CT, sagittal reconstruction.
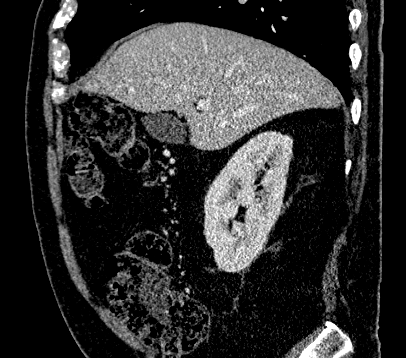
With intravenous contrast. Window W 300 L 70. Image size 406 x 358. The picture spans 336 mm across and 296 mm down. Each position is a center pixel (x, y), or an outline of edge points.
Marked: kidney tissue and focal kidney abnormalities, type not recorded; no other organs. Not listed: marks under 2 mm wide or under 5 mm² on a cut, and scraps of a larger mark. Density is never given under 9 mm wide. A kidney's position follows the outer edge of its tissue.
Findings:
Right kidney tissue: outline (265, 132) (279, 132) (285, 134) (289, 136) (291, 141) (293, 142) (287, 173) (287, 183) (285, 185) (285, 192) (280, 208) (280, 213) (257, 256) (242, 269) (234, 272) (227, 272) (222, 270) (218, 265) (205, 238) (206, 196) (214, 181) (235, 152) (238, 151) (250, 139).
No focal lesion is recorded in the right kidney on this cut.